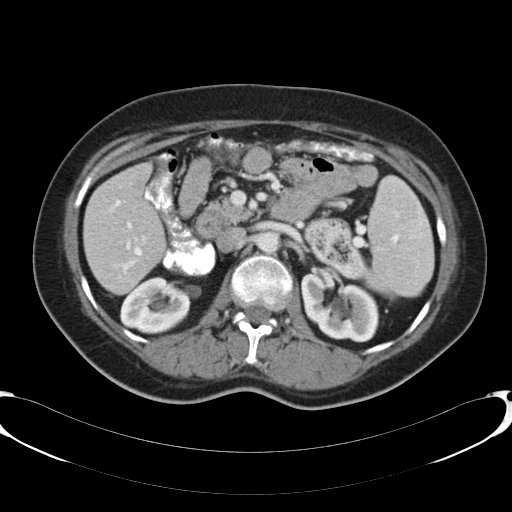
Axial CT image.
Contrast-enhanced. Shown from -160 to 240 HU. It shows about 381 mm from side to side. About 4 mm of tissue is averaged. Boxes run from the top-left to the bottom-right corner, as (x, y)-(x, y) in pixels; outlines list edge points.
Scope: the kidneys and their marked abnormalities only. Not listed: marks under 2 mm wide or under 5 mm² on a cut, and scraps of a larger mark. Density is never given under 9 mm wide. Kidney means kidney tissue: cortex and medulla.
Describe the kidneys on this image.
Right kidney tissue: outline (154, 278) (162, 278) (166, 282) (166, 293) (163, 291) (162, 293) (158, 293) (154, 296) (151, 299) (151, 303) (148, 305) (148, 306) (152, 310) (160, 311) (168, 305) (171, 299) (170, 294) (172, 292) (181, 291) (190, 300) (190, 310) (187, 316) (174, 327) (164, 332) (142, 333) (134, 327) (128, 328) (123, 324) (121, 320) (121, 307) (124, 301) (127, 296) (140, 284). Left kidney tissue: outline (306, 275) (316, 275) (321, 279) (323, 282) (323, 290) (321, 294) (322, 305) (328, 309) (333, 316) (340, 315) (345, 320) (348, 321) (353, 316) (353, 306) (349, 301) (346, 301) (344, 298) (344, 289) (350, 286) (357, 286) (370, 294) (378, 309) (378, 322) (373, 337) (365, 342) (356, 342) (350, 338) (348, 340) (335, 339) (322, 331) (316, 323) (311, 321) (307, 316) (304, 298) (302, 295) (302, 280).
No focal abnormality is recorded in either kidney on this cut.